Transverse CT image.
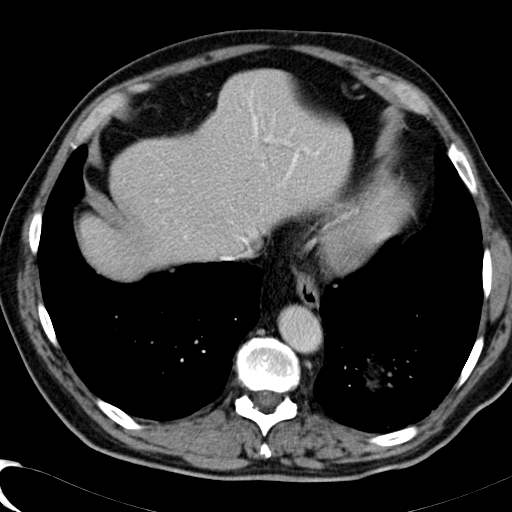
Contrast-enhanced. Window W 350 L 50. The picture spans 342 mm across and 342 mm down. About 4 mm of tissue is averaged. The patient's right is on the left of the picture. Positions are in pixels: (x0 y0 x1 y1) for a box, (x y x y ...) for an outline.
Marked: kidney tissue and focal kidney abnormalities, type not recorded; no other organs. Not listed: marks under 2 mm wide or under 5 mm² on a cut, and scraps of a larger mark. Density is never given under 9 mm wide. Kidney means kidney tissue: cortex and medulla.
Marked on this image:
No kidney is on this slice, which lies roughly 6 cm above the level of the kidneys.